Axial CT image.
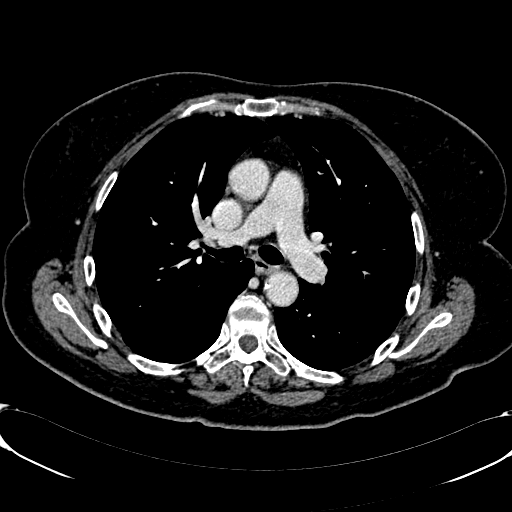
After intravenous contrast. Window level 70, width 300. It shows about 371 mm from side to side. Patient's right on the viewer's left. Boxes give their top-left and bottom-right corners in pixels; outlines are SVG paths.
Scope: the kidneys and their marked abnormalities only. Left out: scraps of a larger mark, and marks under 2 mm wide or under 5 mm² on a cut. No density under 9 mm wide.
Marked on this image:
The slice lies above the level of the kidneys, by about 13 cm; no kidney tissue is cut.